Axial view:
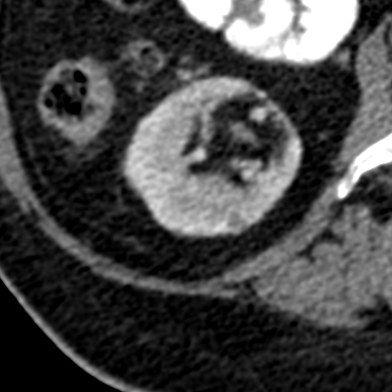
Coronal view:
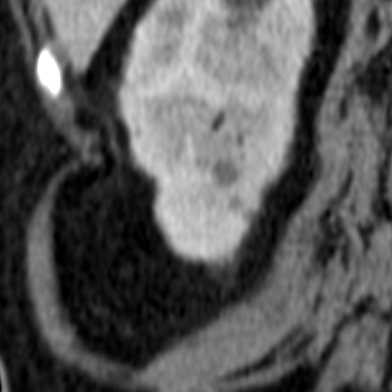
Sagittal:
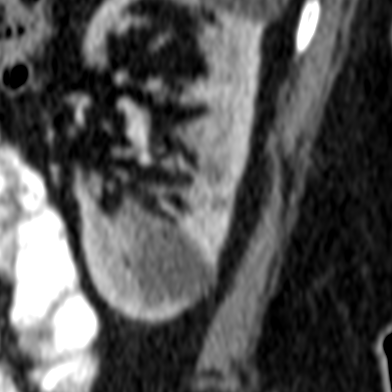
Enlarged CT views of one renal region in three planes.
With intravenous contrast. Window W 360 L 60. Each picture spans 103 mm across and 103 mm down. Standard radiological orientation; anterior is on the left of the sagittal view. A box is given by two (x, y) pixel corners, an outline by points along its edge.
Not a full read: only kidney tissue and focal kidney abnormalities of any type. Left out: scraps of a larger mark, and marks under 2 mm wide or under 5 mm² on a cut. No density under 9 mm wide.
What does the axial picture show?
Right kidney tissue: outline (209, 77) (237, 77) (250, 86) (240, 95) (223, 95) (208, 107) (208, 119) (202, 131) (187, 147) (190, 170) (200, 177) (207, 177) (212, 182) (220, 182) (237, 189) (244, 182) (249, 182) (260, 169) (269, 163) (274, 150) (289, 134) (300, 147) (300, 168) (295, 171) (295, 176) (290, 181) (289, 187) (274, 209) (255, 223) (243, 227) (238, 233) (178, 233) (160, 223) (144, 202) (139, 199) (136, 191) (124, 177) (123, 154) (131, 134) (158, 105) (188, 85) (201, 82).
- Right renal lesion, at (226, 211)-(245, 227); smaller than 5 mm in this plane.
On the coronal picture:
Right kidney tissue: outline (158, 0) (226, 0) (235, 13) (232, 30) (236, 33) (245, 31) (250, 23) (257, 20) (253, 13) (260, 10) (268, 0) (311, 0) (310, 43) (300, 76) (293, 123) (284, 158) (263, 198) (256, 208) (248, 214) (248, 226) (242, 248) (233, 265) (228, 268) (210, 268) (188, 261) (172, 248) (169, 235) (156, 208) (159, 185) (139, 166) (134, 158) (129, 124) (122, 100) (126, 65) (136, 33) (partly outside the picture).
The right kidney has a lesion of 7 by 6 mm, at (212, 157)-(239, 188).
Right renal lesion, at (224, 0)-(270, 18); partly outside the picture.
Right renal lesion, at (227, 197)-(243, 210); under 5 mm on this cut.
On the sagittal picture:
Right kidney tissue: in three parts, outline (79, 181) (84, 182) (95, 201) (98, 212) (103, 216) (156, 216) (161, 219) (162, 226) (142, 249) (138, 258) (137, 272) (144, 299) (149, 303) (185, 301) (188, 305) (166, 324) (140, 325) (136, 323) (94, 282) (82, 231) (82, 213) (77, 202) (77, 183), (87, 0)-(142, 70) and outline (221, 11) (228, 11) (234, 16) (251, 17) (258, 22) (266, 23) (267, 27) (261, 40) (261, 70) (247, 162) (232, 205) (215, 283) (210, 286) (204, 263) (182, 232) (175, 226) (175, 222) (179, 213) (188, 207) (192, 174) (192, 121) (202, 89) (205, 70) (220, 31) (218, 13) (cut off by the picture's edge).
- The right kidney has a lesion of 22 by 20 mm, lower pole, at (134, 221)-(211, 306).
- 6 by 6 mm lesion of the right kidney, at (197, 157)-(224, 184).
- Lesion of the right kidney, at (201, 0)-(293, 24); partly outside the picture.
- Lesion of the right kidney, at (209, 196)-(227, 212); under 5 mm on this cut.
Axial (226, 211)-(245, 227), coronal (227, 197)-(243, 210) and sagittal (209, 196)-(227, 212) show the same lesion: right kidney, posteromedial part, at the junction of the lower pole and interpolar region, under 5 mm on the axial cut.